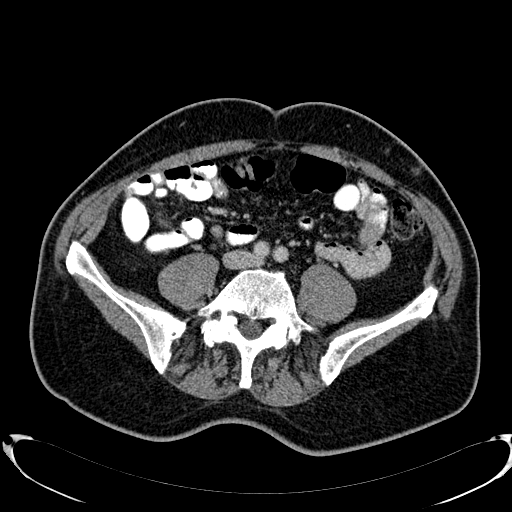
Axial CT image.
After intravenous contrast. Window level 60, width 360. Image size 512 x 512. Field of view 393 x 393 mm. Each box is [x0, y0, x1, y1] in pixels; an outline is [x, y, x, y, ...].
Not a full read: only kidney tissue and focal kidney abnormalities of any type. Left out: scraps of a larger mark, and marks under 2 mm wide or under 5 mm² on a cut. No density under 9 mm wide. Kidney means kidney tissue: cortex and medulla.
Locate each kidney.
No kidney is on this slice, which lies roughly 3 cm below the level of the kidneys.
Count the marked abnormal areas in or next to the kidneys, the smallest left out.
None.